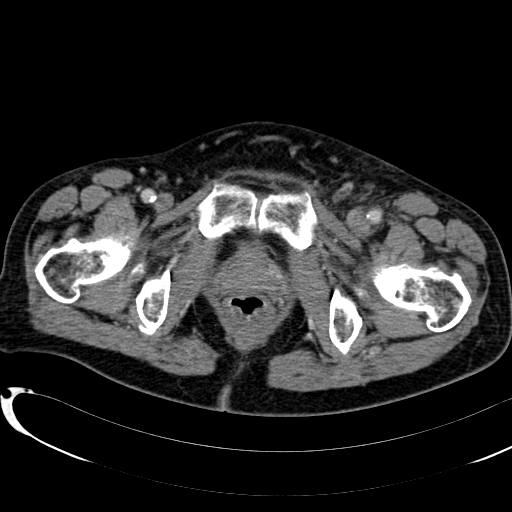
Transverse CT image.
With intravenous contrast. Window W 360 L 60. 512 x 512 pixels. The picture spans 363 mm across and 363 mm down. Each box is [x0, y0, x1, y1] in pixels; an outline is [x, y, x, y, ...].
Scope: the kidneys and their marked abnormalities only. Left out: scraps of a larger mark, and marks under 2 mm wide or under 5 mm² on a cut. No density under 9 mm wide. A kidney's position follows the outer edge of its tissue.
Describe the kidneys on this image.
No kidney is on this slice, which lies about 15 cm below the level of the kidneys.